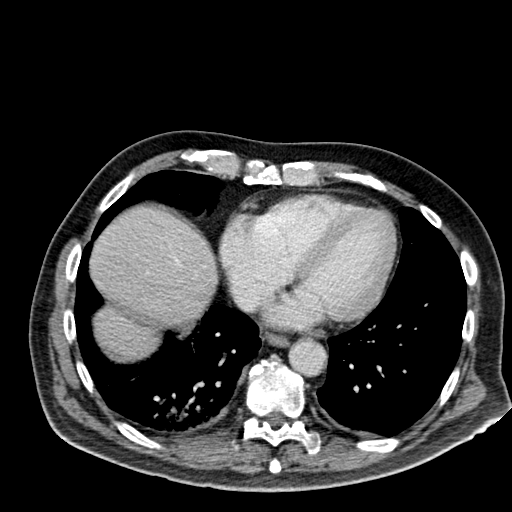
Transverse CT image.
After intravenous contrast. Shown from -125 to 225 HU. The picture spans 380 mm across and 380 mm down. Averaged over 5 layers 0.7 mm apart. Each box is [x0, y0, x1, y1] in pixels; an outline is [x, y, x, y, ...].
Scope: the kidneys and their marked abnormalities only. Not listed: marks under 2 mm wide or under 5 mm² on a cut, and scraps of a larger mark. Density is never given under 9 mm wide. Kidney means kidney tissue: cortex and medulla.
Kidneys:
This slice is about 8 cm above the level of the kidney and shows no kidney.